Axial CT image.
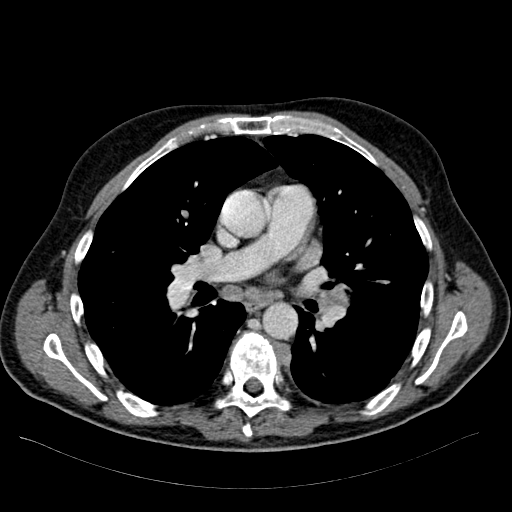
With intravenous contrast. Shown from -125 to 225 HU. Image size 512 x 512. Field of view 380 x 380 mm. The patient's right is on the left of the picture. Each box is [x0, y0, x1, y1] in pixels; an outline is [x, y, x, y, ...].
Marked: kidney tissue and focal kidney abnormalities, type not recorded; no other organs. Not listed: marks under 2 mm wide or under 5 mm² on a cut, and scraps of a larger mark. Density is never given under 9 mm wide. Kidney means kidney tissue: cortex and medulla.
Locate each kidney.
No kidney is on this slice, which lies about 15 cm above the level of the kidneys.
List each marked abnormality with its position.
None.